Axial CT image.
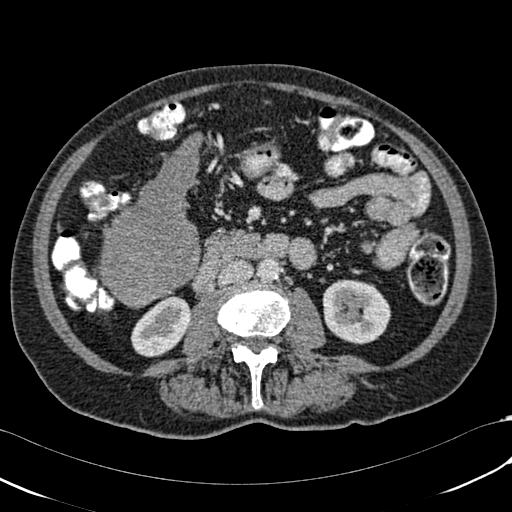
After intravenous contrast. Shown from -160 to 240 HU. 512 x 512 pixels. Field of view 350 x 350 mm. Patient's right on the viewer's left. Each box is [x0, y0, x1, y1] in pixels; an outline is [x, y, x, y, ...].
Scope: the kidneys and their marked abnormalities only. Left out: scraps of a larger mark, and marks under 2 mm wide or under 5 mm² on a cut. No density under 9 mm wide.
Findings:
Right kidney tissue: outline [171, 297, 181, 298, 189, 307, 190, 321, 185, 334, 181, 340, 167, 354, 157, 357, 145, 357, 138, 354, 133, 347, 131, 336, 137, 323, 147, 312, 156, 307, 162, 300], cut through its lower third. Left kidney tissue: outline [342, 280, 354, 280, 363, 282, 371, 287, 376, 288, 384, 297, 390, 309, 390, 316, 383, 334, 373, 341, 354, 342, 351, 340, 347, 340, 338, 336, 328, 328, 325, 316, 323, 315, 323, 295, 335, 283, 340, 282]; the slice crosses its lower third.
No lesion is recorded in either kidney on this cut.